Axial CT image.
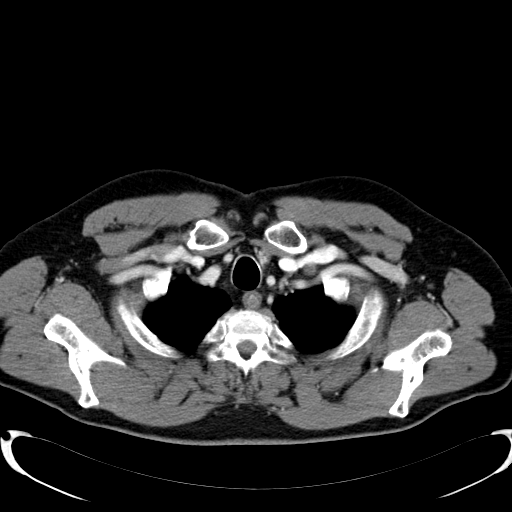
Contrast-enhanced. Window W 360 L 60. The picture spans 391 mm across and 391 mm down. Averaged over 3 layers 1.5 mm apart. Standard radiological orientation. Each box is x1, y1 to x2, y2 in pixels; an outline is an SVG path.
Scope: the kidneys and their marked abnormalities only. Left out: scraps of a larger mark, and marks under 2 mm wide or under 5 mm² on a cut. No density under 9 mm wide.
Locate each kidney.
No kidney is on this slice, which lies about 30 cm above the level of the kidney.
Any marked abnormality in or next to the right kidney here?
No.
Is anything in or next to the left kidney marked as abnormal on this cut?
No.